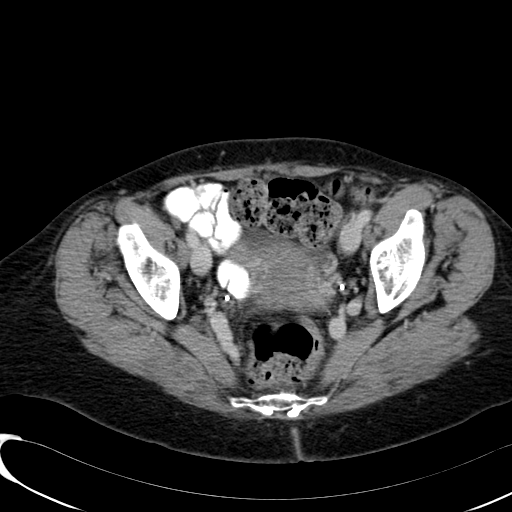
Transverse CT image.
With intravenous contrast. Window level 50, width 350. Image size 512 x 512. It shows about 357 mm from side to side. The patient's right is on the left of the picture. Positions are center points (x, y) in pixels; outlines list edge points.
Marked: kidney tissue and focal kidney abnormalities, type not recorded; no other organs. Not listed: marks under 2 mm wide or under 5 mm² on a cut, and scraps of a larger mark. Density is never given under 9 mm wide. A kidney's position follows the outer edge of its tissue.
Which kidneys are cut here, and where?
The slice lies below the level of the kidneys, by about 13 cm; no kidney tissue is cut.
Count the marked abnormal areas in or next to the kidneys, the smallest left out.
None.